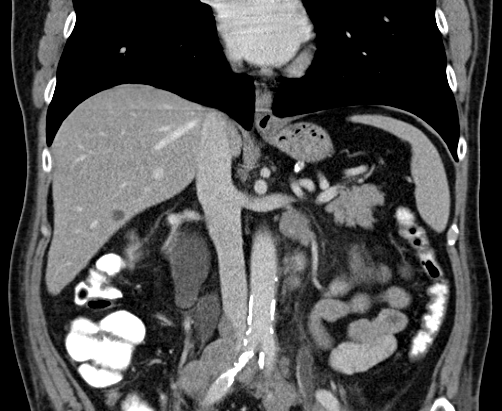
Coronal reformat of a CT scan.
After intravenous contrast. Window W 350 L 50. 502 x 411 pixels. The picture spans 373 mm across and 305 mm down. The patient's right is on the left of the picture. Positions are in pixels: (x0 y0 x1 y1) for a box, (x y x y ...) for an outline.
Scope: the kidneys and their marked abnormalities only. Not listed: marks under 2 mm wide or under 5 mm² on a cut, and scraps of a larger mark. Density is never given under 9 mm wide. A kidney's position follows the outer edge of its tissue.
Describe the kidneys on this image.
Right kidney tissue: (125 231 139 267). Left kidney tissue: (351 255 364 273).
No focal abnormality is marked in either kidney on this image.